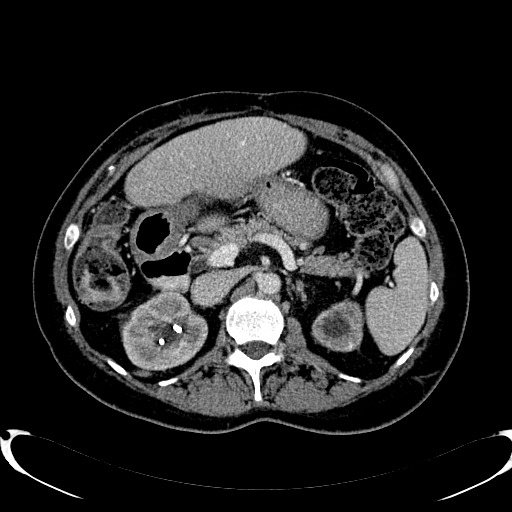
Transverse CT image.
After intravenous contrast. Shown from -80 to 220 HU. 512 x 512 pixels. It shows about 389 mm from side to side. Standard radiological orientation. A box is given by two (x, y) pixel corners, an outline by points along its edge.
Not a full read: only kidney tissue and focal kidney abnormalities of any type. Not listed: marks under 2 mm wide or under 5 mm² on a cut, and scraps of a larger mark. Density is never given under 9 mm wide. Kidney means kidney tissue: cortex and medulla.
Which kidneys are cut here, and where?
The right renal parenchyma is at (119, 292)-(210, 372). The left renal parenchyma is at (310, 299)-(365, 354); the slice crosses its upper pole.
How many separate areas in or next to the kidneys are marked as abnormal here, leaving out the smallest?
None.
No focal abnormality is marked in either kidney on this image.